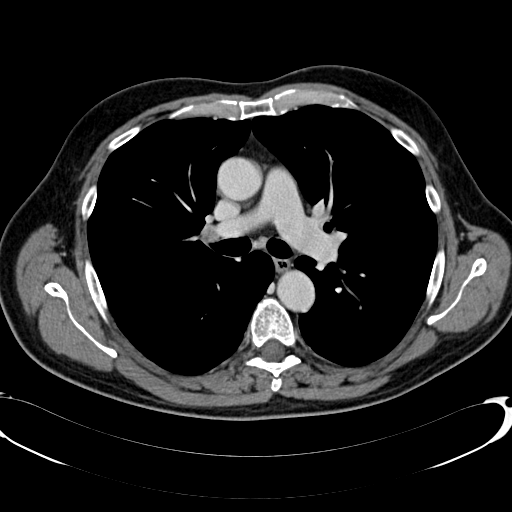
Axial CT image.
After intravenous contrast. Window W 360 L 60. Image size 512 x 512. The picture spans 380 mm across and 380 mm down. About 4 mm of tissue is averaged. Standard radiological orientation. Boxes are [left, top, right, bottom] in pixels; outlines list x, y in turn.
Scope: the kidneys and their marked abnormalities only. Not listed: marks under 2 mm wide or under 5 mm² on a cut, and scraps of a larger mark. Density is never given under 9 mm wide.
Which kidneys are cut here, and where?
No kidney is on this slice, which lies roughly 14 cm above the level of the kidneys.
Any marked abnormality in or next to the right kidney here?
No.
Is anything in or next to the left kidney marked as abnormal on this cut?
No.